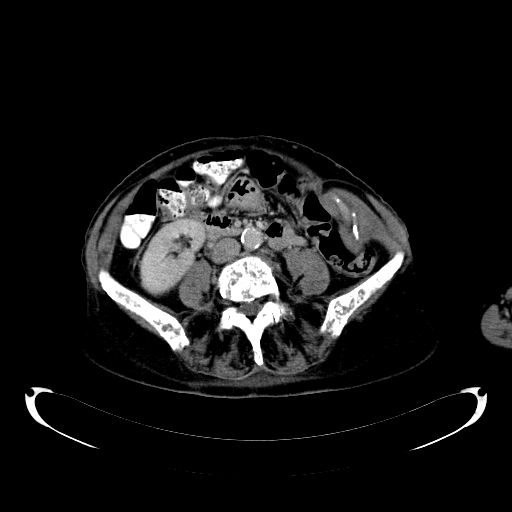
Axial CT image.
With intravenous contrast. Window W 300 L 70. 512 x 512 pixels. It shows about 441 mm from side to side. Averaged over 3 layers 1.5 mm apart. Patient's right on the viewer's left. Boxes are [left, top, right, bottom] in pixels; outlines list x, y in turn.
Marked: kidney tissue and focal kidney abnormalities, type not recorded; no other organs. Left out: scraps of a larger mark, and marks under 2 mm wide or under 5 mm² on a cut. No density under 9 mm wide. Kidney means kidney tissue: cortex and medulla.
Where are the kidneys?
Right kidney tissue: outline [180, 219, 193, 219, 199, 221, 205, 228, 206, 239, 202, 245, 202, 248, 195, 255, 196, 258, 193, 265, 178, 283, 167, 293, 164, 293, 159, 296, 152, 295, 143, 289, 141, 283, 141, 261, 143, 255, 147, 246, 159, 230, 166, 224]. The left kidney is not seen on this cut.
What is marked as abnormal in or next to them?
No focal abnormality is recorded in the right kidney on this cut.